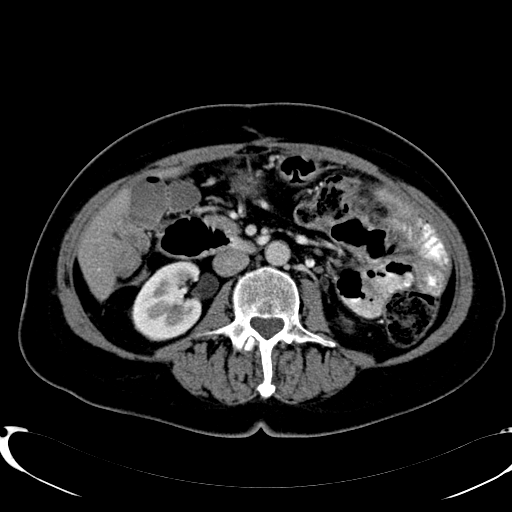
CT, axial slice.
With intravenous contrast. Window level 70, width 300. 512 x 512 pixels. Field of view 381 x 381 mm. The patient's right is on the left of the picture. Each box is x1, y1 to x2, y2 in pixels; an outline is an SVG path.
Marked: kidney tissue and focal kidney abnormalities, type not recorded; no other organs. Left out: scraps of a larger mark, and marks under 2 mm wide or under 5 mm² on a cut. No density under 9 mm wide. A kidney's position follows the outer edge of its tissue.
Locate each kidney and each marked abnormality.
Right kidney x1=130 y1=260 x2=204 y2=342. The left renal parenchyma is at x1=343 y1=318 x2=355 y2=334.
No focal lesion is recorded in either kidney on this cut.